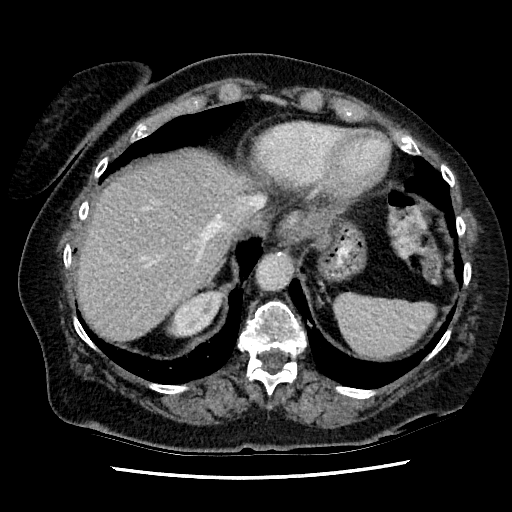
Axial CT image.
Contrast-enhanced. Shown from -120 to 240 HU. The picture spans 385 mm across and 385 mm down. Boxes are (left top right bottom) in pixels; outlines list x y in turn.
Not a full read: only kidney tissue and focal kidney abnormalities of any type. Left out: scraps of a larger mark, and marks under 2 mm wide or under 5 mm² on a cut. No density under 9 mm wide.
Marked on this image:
Right kidney tissue: (167 289 224 339); the slice crosses its upper third. The left kidney is not seen on this cut.
The right kidney shows no marked lesion here.